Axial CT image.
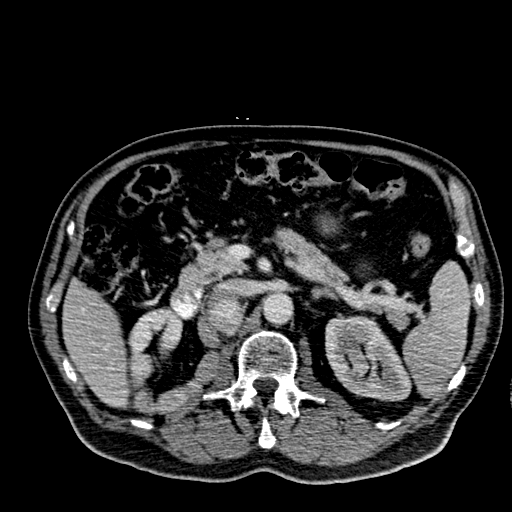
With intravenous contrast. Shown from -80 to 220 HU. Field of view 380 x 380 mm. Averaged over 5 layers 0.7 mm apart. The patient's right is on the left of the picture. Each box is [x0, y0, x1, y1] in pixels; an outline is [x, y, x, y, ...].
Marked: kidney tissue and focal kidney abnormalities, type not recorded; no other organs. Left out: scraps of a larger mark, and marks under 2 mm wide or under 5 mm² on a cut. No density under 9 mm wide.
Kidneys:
The right renal parenchyma is at [207, 295, 247, 336], as outlined; it is close to the midline and possibly not kidney. The left renal parenchyma is at [324, 315, 413, 404], at the level of its upper third.
No focal abnormality is recorded in either kidney on this cut.